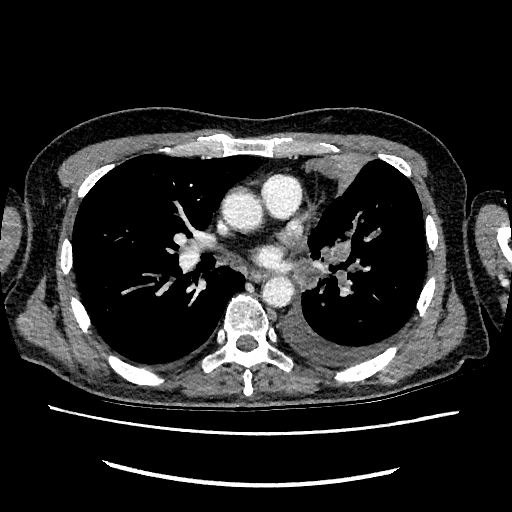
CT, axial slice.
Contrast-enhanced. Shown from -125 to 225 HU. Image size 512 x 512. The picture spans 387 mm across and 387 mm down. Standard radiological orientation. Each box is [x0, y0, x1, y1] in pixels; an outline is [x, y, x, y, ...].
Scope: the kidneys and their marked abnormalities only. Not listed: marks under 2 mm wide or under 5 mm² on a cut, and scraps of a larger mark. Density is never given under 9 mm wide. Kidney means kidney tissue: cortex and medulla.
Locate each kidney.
The slice lies above the level of the kidney, by roughly 15 cm; no kidney tissue is cut.
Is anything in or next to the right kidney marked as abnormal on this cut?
No.
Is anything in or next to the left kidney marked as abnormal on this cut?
No.